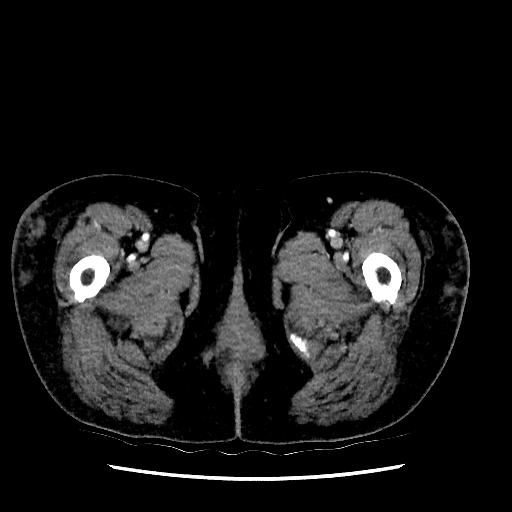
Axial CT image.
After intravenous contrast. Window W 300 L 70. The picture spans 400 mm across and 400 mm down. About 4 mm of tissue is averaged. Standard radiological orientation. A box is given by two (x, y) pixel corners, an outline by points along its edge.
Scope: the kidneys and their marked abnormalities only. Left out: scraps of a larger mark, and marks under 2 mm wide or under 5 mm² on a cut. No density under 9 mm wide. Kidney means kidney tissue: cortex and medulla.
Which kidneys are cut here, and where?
No kidney is on this slice, which lies about 20 cm below the level of the kidneys.
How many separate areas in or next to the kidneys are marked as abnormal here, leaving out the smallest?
None.